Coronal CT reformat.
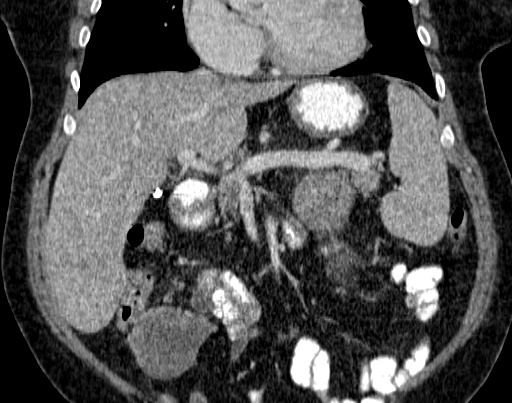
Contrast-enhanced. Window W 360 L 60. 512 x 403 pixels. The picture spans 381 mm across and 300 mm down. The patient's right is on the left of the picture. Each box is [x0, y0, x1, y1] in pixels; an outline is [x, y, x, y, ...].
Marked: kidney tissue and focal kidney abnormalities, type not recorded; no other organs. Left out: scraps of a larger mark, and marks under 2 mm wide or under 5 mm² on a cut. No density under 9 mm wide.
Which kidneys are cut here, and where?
The right kidney is not seen on this cut. No left kidney tissue is outlined on this cut, only the mass.
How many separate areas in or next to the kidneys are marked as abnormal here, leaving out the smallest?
One.
44 mm mass next to the left kidney, outline [320, 173, 332, 173, 336, 175, 348, 187, 353, 201, 347, 213, 348, 215, 337, 223, 339, 225, 338, 226, 330, 230, 315, 230, 302, 216, 296, 213, 295, 198, 297, 186, 304, 179, 312, 177, 314, 175, 318, 175]; more likely arising from the adrenal gland than from the kidney; about 60 HU inside.